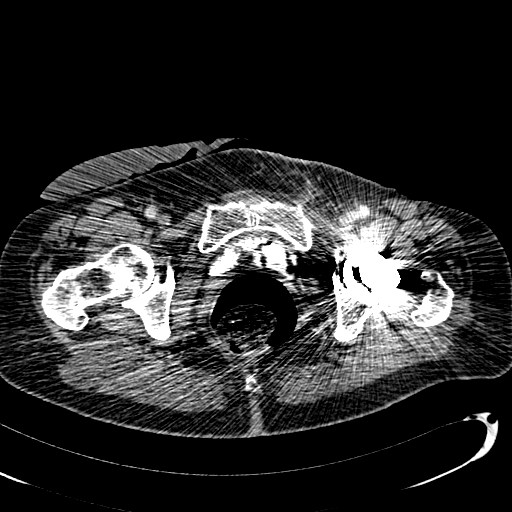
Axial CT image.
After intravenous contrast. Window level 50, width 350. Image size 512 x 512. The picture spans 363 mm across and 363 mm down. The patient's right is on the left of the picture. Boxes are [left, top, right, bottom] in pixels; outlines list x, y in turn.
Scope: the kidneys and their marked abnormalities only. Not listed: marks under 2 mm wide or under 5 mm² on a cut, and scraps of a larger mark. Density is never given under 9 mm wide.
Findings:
This slice is roughly 15 cm below the level of the kidneys and shows no kidney.